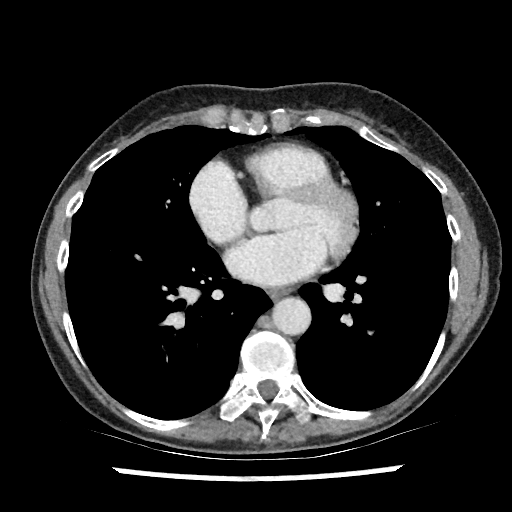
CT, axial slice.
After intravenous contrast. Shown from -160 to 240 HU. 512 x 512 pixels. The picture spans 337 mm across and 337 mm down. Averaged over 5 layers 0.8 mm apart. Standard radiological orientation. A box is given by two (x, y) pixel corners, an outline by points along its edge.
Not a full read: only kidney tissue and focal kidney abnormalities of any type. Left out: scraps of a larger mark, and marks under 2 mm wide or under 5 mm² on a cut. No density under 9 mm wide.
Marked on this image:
No kidney is on this slice, which lies about 10 cm above the level of the kidneys.